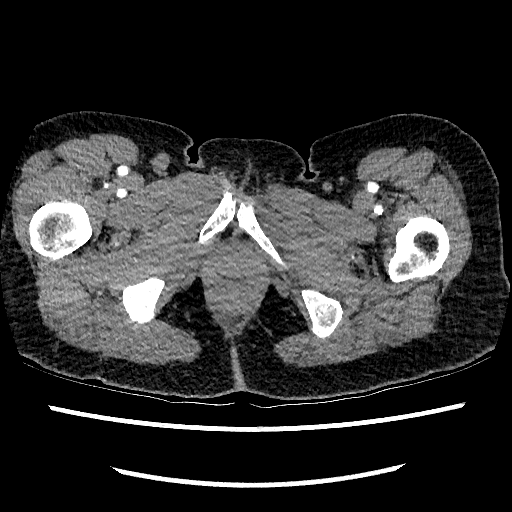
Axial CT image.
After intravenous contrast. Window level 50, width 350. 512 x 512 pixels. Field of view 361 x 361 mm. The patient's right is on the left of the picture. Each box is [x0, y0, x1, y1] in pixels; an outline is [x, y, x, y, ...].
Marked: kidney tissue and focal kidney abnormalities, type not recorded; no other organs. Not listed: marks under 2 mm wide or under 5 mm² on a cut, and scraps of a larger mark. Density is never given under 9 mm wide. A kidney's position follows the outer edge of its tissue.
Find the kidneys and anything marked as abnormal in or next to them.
The slice lies below the level of the kidneys, by about 18 cm; no kidney tissue is cut.